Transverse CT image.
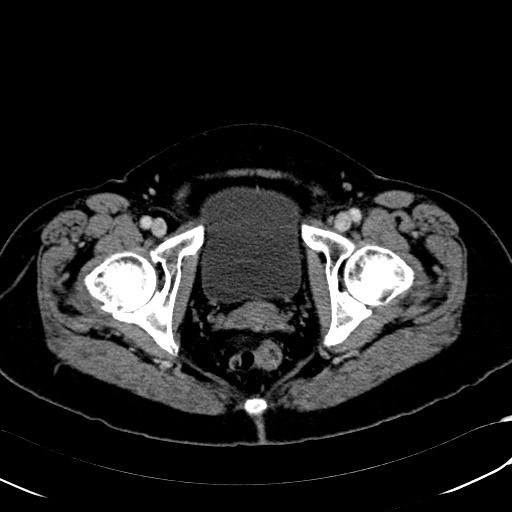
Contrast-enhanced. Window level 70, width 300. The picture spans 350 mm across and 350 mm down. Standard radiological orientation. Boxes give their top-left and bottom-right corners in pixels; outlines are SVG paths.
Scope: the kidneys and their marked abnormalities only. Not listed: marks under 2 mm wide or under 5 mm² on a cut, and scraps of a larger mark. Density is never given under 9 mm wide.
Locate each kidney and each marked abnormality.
This slice is roughly 16 cm below the level of the kidneys and shows no kidney.